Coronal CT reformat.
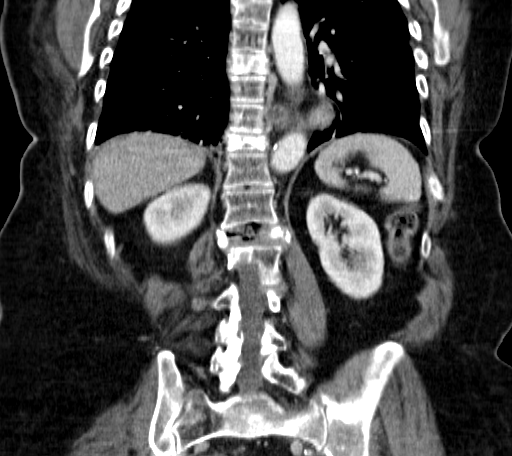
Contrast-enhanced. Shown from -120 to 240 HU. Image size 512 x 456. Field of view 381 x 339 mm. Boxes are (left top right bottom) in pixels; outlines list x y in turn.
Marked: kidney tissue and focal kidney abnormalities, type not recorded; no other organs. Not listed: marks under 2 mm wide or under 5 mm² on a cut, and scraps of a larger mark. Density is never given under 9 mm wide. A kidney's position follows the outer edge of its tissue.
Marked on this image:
The right renal parenchyma is at (143 181 212 246). The left renal parenchyma is at (304 192 386 301).
No abnormality is recorded in either kidney on this cut.